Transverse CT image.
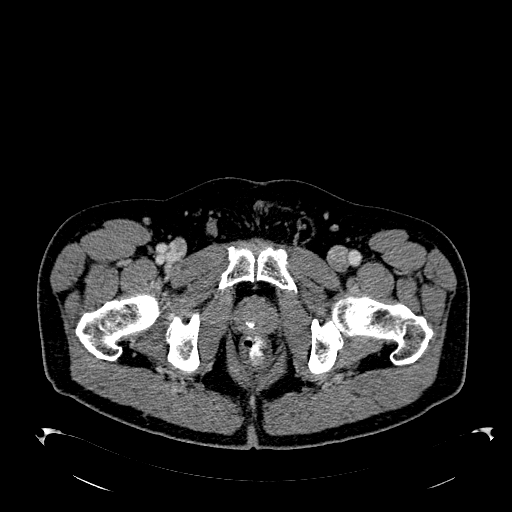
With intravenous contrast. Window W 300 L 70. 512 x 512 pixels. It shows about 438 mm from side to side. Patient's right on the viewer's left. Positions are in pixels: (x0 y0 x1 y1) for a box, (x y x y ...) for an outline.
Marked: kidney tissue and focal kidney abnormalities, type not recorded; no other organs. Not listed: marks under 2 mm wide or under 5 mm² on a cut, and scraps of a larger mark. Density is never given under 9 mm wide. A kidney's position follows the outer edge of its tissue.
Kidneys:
This slice is about 18 cm below the level of the kidneys and shows no kidney.